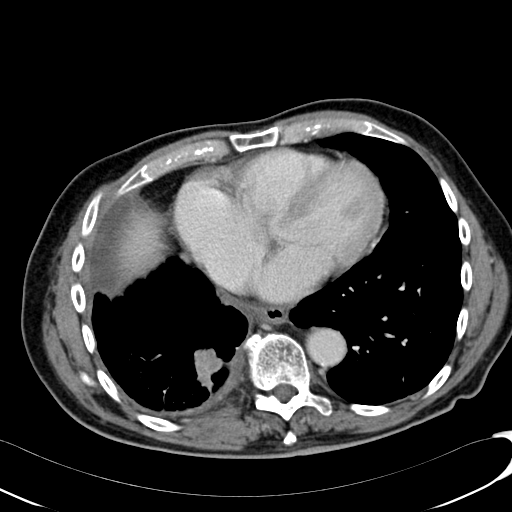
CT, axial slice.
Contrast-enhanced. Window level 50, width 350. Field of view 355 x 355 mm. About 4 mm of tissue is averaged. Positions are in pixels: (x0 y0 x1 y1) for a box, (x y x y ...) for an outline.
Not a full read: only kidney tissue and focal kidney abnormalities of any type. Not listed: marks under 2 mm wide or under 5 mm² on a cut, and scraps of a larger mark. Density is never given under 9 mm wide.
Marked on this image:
No kidney is on this slice, which lies roughly 8 cm above the level of the kidneys.